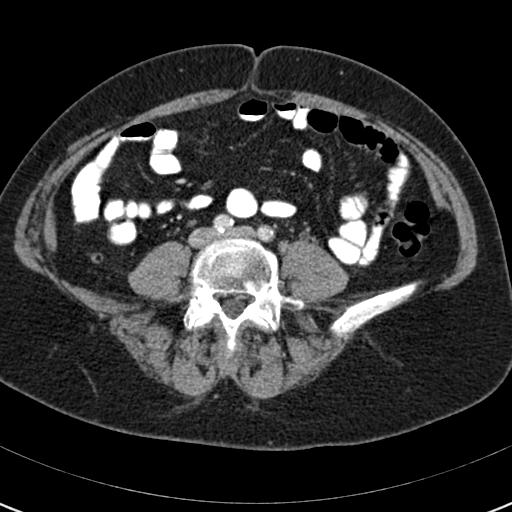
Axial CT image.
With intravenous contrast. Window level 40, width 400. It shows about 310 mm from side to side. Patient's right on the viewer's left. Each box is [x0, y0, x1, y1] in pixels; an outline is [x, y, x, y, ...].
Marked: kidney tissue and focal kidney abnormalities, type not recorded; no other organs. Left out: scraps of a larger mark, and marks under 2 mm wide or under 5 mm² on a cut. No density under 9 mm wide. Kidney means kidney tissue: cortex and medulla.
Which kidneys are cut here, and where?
No kidney is on this slice, which lies about 6 cm below the level of the kidneys.
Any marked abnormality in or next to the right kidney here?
No.
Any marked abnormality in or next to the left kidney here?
No.